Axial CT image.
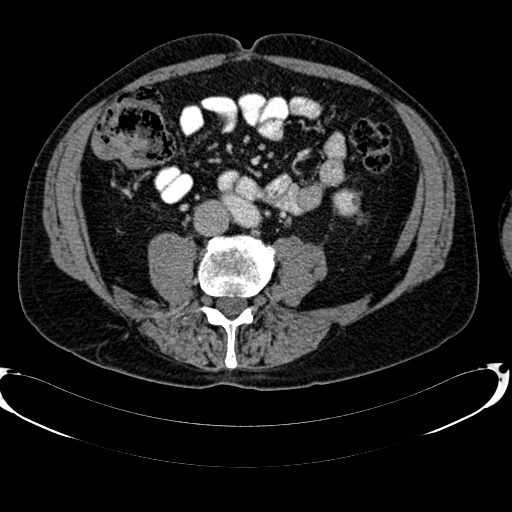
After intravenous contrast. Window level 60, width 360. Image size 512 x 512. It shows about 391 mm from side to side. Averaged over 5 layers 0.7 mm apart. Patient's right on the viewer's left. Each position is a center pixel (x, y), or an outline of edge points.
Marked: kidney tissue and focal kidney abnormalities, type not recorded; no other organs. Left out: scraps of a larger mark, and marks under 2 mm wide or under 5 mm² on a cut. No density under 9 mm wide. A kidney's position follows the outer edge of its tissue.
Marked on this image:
The right kidney is not seen on this cut. Left kidney tissue: outline (343, 190) (354, 192) (355, 194) (352, 201) (352, 203) (355, 206) (358, 206) (358, 208) (354, 215) (350, 216) (340, 215) (337, 211) (337, 209) (334, 206) (334, 195) (337, 192), at the level of its lower third.
Focal abnormality of the left kidney, lateral part, 6 x 6 mm, at center (355, 202).